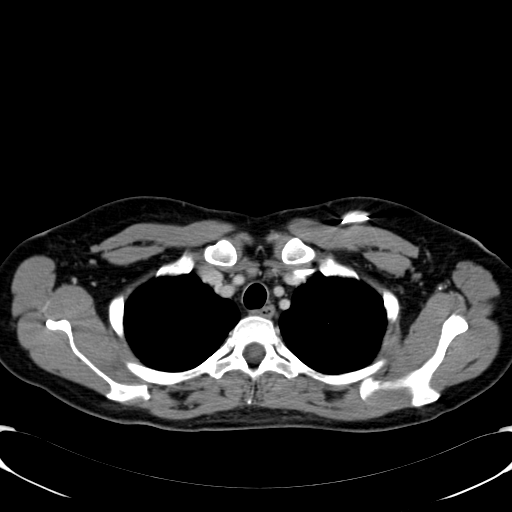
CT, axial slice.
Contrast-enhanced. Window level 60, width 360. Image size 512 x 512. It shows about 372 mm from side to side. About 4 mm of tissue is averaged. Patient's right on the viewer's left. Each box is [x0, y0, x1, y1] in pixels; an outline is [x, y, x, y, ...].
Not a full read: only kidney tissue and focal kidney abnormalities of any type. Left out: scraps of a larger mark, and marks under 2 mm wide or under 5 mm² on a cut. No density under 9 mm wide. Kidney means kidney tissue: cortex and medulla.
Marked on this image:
The slice lies above the level of the kidneys, by roughly 19 cm; no kidney tissue is cut.